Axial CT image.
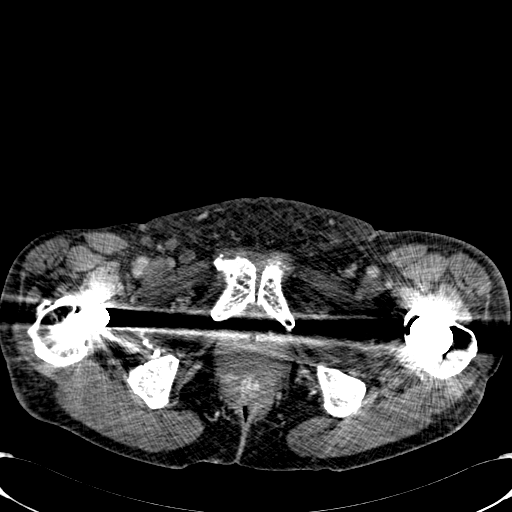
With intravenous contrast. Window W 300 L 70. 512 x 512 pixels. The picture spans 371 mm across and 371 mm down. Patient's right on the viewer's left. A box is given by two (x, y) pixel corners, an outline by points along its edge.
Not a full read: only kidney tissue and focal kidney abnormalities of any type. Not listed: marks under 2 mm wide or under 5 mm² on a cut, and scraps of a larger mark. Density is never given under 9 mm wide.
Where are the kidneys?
This slice is about 19 cm below the level of the kidneys and shows no kidney.
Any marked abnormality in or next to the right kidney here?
No.
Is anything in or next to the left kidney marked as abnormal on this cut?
No.